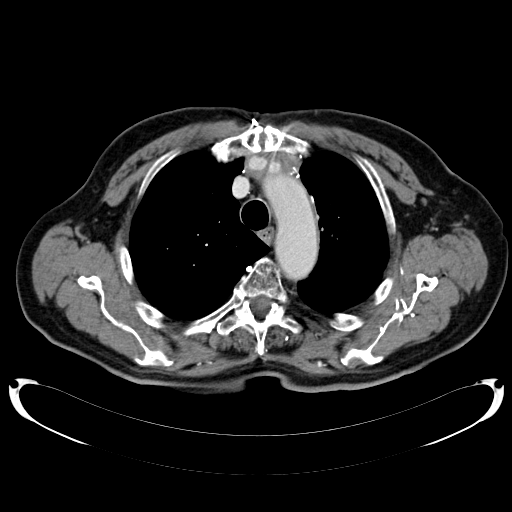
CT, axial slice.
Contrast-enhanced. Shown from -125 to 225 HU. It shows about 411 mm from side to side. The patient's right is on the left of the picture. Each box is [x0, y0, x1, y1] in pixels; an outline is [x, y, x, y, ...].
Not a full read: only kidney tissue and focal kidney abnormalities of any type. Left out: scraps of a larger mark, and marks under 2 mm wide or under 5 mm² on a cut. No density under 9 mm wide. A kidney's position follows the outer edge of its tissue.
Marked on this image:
No kidney is on this slice, which lies roughly 21 cm above the level of the kidneys.